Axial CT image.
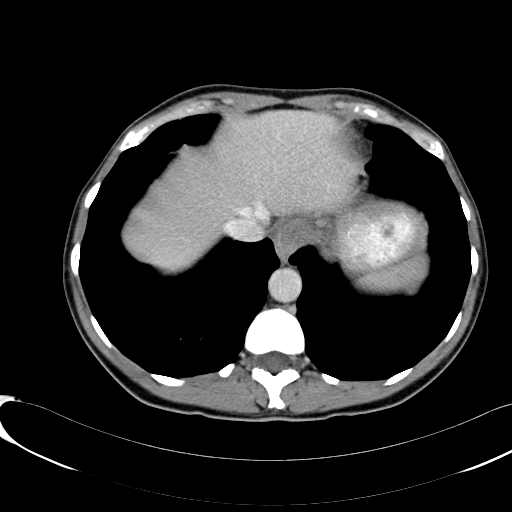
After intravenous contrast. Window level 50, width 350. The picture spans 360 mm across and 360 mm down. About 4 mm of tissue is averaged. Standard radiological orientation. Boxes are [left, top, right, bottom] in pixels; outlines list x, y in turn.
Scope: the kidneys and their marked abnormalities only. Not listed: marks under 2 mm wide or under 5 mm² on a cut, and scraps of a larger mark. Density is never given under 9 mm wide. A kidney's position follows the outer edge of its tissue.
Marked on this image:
The slice lies above the level of the kidneys, by less than 3 cm; no kidney tissue is cut.